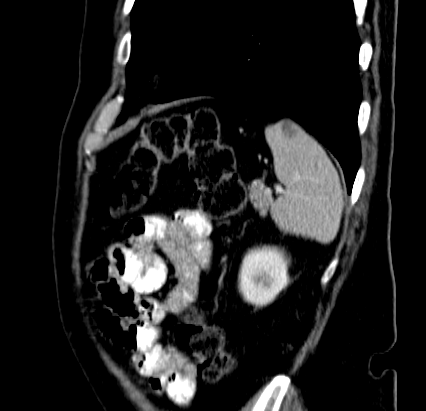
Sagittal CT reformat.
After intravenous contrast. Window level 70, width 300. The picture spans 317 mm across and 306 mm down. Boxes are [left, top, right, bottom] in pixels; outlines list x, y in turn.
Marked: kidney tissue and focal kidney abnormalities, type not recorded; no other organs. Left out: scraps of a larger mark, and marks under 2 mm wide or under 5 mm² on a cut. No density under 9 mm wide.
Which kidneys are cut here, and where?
The left renal parenchyma is at [237, 245, 291, 310].
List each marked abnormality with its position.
No lesion is recorded in the left kidney on this cut.